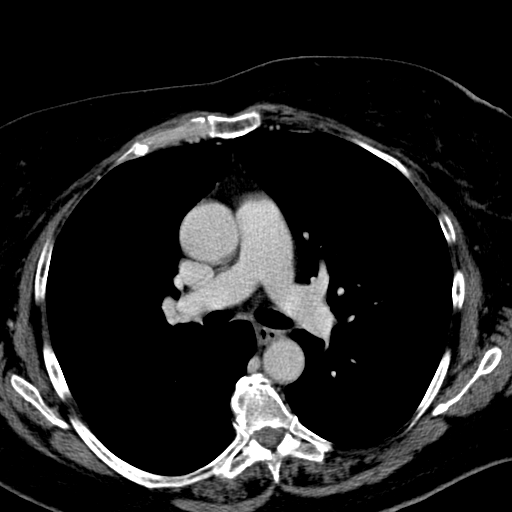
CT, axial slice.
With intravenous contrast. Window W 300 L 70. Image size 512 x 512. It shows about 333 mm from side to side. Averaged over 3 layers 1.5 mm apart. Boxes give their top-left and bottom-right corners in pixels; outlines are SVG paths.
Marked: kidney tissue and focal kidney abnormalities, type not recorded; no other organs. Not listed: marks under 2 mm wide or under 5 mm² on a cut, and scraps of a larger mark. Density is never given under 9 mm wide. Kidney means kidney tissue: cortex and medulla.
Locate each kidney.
This slice is roughly 15 cm above the level of the kidneys and shows no kidney.
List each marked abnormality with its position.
None.